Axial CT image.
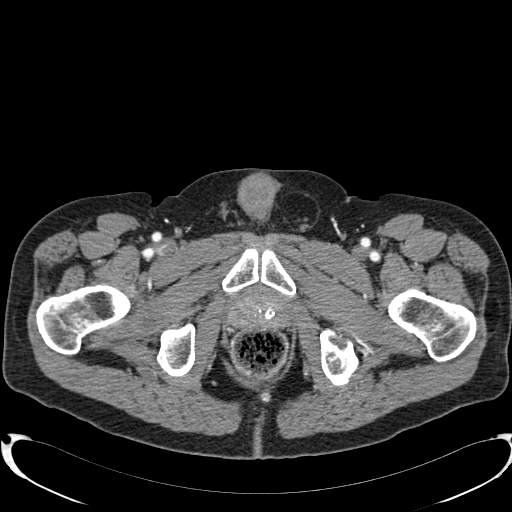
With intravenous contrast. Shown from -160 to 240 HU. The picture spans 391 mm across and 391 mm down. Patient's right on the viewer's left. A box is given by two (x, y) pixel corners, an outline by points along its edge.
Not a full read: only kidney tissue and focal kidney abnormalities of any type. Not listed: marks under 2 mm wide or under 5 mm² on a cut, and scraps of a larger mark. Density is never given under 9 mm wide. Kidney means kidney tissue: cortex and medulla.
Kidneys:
The slice lies below the level of the kidney, by about 19 cm; no kidney tissue is cut.